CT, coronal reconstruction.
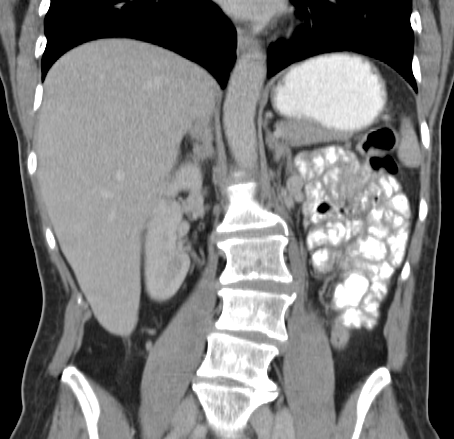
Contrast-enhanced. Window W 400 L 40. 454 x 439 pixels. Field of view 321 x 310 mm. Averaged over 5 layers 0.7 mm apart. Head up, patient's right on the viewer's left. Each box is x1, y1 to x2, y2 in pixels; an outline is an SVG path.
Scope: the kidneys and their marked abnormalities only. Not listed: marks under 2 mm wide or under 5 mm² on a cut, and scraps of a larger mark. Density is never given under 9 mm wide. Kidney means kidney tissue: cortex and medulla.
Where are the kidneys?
Right kidney tissue: outline M186 161L195 163L200 172V178L196 185H192L188 190L183 191L179 194L177 202L178 206L181 209V217L175 236L176 243L178 247L176 249L179 252L188 255L190 267L188 269L187 275L177 292L166 301H156L148 293L146 285V277L144 273L145 235L147 226L154 213L157 199L161 190L171 181L173 175Z. The left kidney is not seen on this cut.
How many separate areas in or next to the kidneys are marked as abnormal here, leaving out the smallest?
None.
No focal abnormality is marked in the right kidney on this image.